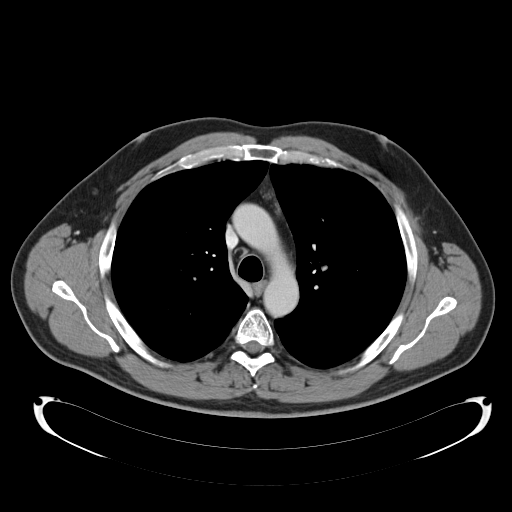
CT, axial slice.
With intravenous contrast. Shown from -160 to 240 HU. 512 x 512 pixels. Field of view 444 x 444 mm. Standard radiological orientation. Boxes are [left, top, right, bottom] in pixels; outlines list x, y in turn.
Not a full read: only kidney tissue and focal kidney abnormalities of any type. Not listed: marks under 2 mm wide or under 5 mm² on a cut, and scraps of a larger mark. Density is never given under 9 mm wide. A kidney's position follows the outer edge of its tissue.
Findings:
No kidney is on this slice, which lies about 20 cm above the level of the kidneys.